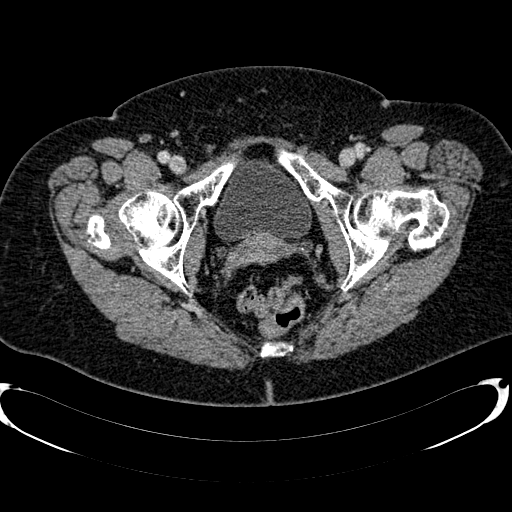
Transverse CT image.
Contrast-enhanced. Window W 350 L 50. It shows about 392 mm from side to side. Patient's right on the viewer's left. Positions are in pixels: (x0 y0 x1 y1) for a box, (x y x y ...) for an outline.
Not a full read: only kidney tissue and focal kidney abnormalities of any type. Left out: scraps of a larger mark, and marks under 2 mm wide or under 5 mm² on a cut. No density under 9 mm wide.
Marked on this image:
This slice is roughly 16 cm below the level of the kidneys and shows no kidney.